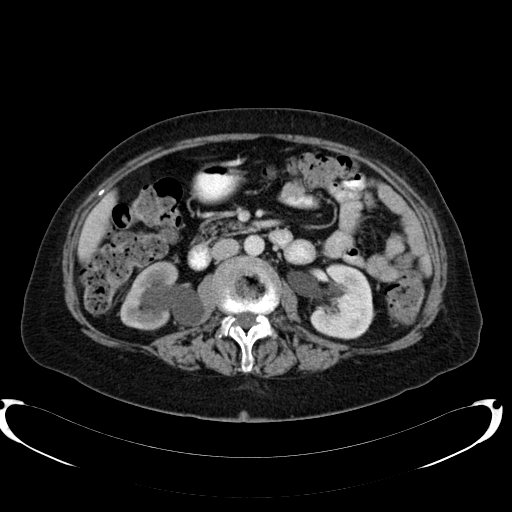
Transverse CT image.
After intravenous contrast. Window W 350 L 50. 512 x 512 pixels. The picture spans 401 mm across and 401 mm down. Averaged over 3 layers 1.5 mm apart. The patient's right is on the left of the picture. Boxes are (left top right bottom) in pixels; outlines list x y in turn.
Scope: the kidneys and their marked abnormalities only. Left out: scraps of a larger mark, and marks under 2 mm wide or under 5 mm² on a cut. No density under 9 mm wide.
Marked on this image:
The right renal parenchyma is at (119 260 179 332). Left kidney tissue: (310 262 375 340); the slice crosses its interpolar region.
No focal abnormality is recorded in either kidney on this cut.